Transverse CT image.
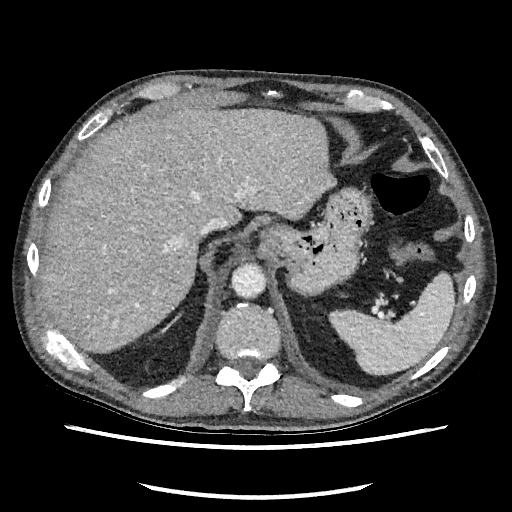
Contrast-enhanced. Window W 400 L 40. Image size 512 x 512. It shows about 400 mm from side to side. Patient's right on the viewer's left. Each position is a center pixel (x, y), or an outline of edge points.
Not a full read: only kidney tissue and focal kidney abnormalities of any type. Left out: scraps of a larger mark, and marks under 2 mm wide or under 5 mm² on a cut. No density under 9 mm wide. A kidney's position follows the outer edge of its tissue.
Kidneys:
The slice lies above the level of the kidneys, by less than 3 cm; no kidney tissue is cut.